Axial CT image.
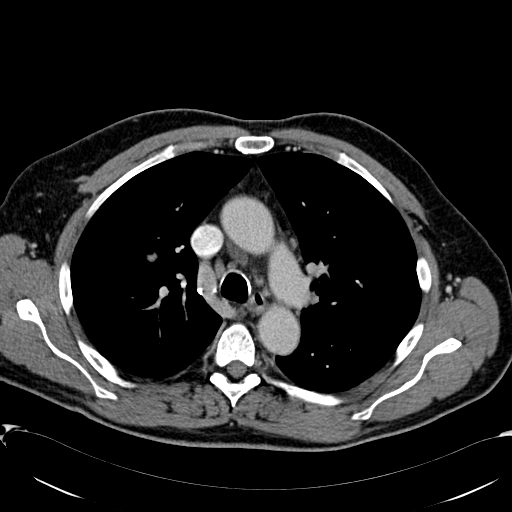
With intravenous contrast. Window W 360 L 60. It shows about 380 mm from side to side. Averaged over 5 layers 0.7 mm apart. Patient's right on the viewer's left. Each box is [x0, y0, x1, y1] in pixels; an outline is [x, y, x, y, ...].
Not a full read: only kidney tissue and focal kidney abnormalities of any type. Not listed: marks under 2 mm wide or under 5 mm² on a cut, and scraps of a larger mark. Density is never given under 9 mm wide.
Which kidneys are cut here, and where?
The slice lies above the level of the kidney, by roughly 19 cm; no kidney tissue is cut.
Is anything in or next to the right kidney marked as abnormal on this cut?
No.
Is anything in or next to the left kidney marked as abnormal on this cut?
No.